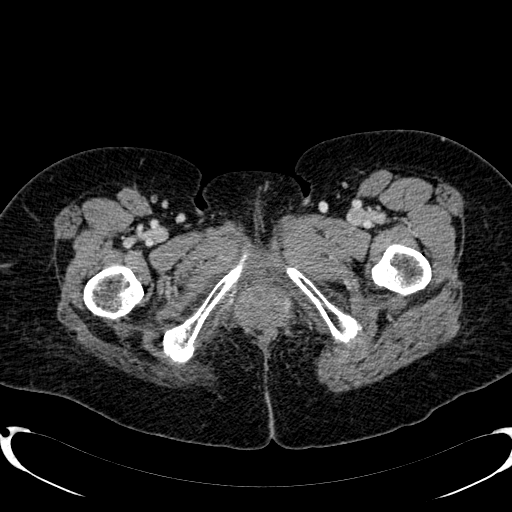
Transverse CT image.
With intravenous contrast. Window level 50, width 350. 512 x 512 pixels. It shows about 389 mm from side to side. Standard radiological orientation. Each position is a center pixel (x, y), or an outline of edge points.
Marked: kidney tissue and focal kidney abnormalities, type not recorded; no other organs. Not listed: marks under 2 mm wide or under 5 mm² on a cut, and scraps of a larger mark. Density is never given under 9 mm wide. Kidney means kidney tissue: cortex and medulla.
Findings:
This slice is roughly 23 cm below the level of the kidneys and shows no kidney.